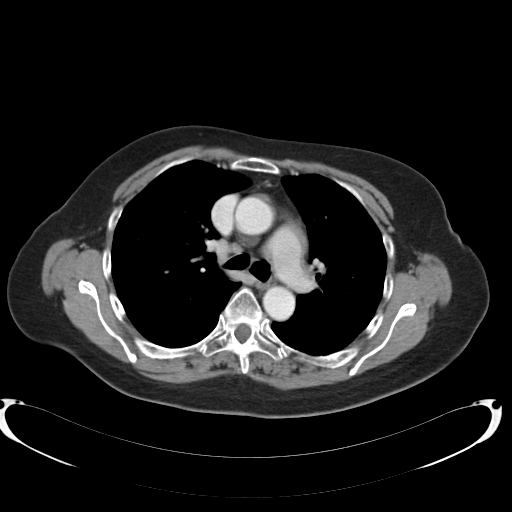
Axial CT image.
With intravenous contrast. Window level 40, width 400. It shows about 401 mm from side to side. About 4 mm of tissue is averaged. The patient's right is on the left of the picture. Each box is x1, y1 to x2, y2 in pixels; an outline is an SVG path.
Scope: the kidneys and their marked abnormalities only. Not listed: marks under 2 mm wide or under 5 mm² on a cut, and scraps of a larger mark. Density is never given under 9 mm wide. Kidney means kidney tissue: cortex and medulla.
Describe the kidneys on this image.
This slice is about 16 cm above the level of the kidneys and shows no kidney.